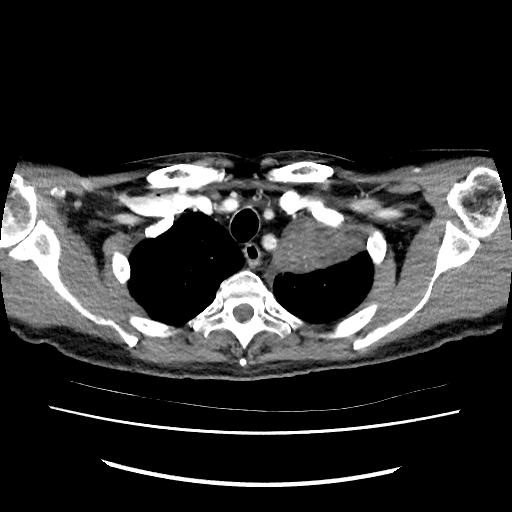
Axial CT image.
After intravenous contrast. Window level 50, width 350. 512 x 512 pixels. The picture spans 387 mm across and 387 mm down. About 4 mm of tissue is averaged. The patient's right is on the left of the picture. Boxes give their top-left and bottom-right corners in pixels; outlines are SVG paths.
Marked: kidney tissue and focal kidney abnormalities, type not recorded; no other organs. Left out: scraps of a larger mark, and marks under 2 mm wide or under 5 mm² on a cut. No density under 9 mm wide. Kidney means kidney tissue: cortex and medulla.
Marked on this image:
This slice is roughly 25 cm above the level of the kidney and shows no kidney.